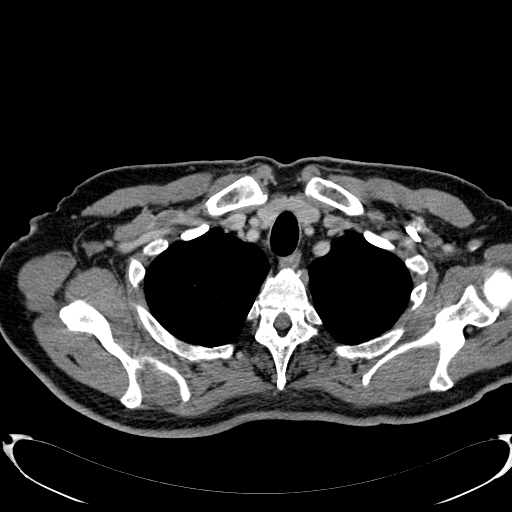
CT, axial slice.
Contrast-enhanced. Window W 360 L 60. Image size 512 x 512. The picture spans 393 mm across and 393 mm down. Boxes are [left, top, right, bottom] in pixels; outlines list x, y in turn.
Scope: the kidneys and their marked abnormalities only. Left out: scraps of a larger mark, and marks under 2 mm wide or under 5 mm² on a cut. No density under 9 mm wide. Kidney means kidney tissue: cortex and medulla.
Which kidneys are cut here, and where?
The slice lies above the level of the kidneys, by about 27 cm; no kidney tissue is cut.
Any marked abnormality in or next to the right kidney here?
No.
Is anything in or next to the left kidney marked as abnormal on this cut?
No.